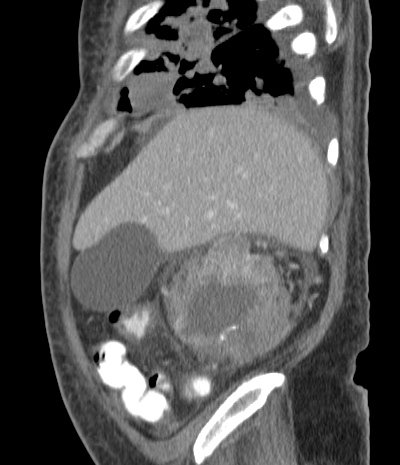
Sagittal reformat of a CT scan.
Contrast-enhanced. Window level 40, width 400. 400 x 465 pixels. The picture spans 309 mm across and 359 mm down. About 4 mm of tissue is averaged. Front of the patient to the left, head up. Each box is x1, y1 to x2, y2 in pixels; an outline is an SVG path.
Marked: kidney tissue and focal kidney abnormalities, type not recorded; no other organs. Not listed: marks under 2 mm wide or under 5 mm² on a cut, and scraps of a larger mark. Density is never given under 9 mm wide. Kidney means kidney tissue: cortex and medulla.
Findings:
No right kidney tissue is outlined on this cut, only the lesion.
Lesion of the right kidney, 104 by 102 mm, outline M224 233H243L248 236L250 241L249 252L252 255H263L266 257H270L268 259L272 262L274 269L278 273V284L289 289L292 302L298 307H295L291 313L289 323L293 325V328L287 340L274 347L268 354L253 358L251 363L240 364L235 367L234 364L209 363L208 362L210 358L208 356H194L190 354L193 349L191 346H186L184 348H174L171 346V341L173 339L171 337L172 333L169 323L172 322L168 320L169 317L166 312V302L170 299L167 297L165 292L170 288L167 286V283H171L176 280L171 276H168L173 274L179 270H183L184 269L182 266L184 261L198 258L212 247V241L217 235Z; average density 45 HU.